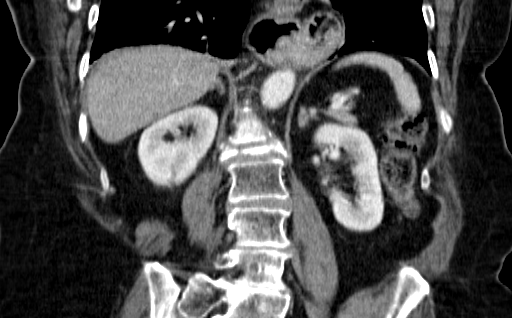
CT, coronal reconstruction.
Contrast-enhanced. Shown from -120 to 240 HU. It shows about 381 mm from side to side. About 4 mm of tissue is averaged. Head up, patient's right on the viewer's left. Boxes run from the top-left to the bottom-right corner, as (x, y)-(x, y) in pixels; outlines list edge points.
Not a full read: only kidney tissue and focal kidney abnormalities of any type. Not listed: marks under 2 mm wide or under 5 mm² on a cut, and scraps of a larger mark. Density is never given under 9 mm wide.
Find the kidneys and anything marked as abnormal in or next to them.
Right kidney tissue: (136, 104)-(220, 188). Left kidney tissue: (312, 122)-(386, 233).
No focal abnormality is marked in either kidney on this image.